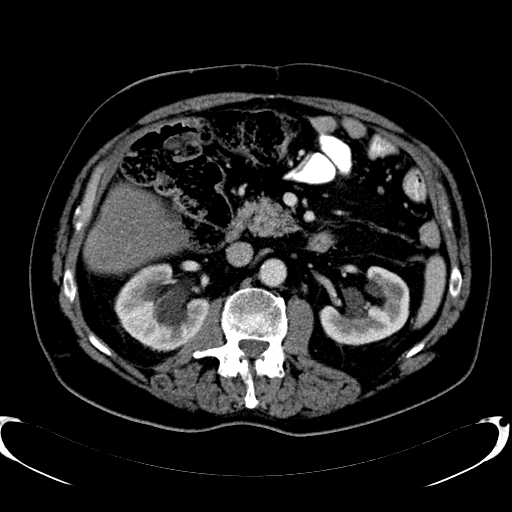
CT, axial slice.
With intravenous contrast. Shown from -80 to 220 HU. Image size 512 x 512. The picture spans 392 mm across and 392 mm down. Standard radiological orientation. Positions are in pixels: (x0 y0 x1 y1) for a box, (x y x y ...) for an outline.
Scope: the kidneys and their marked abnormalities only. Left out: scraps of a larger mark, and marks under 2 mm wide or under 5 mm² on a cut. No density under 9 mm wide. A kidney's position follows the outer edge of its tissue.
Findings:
Right kidney tissue: outline (159 264 170 265 172 270 171 280 167 283 160 283 150 295 150 299 153 302 153 316 160 324 165 325 168 328 177 328 183 322 185 316 187 315 188 304 192 300 204 299 209 303 208 316 206 317 204 324 201 326 199 332 195 336 190 338 189 341 182 346 170 351 154 350 151 346 145 346 136 338 131 336 131 334 128 333 121 325 120 318 115 308 116 299 118 298 118 295 125 285 125 283 130 280 140 270 147 268 148 266). Left kidney tissue: outline (370 266 380 266 381 268 387 269 390 272 397 274 408 285 408 319 406 320 404 327 398 330 396 333 394 333 392 336 386 337 383 340 368 342 367 344 360 345 340 344 339 342 334 341 331 337 329 337 325 332 323 325 321 324 320 313 324 307 332 306 348 319 354 319 355 317 366 316 368 308 372 306 382 307 384 305 384 299 375 286 375 284 370 281 370 279 367 277 367 270); the slice crosses its mid portion.
1.3 x 1.0 cm focal abnormality of the left kidney, anterolateral part, at (387 283 405 300); mean about 40 HU, darker than the nearby kidney tissue (about 90 HU).
No focal abnormality is recorded in the right kidney on this cut.